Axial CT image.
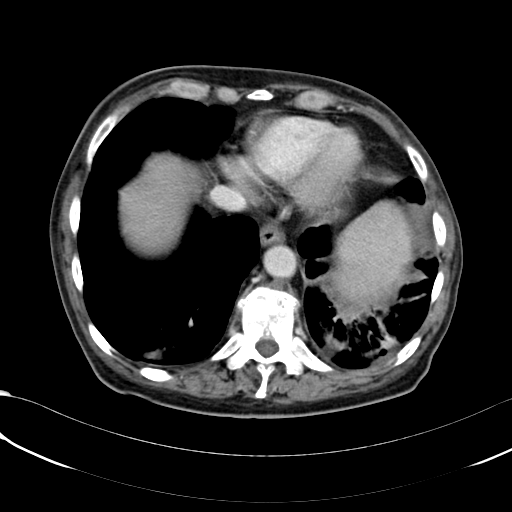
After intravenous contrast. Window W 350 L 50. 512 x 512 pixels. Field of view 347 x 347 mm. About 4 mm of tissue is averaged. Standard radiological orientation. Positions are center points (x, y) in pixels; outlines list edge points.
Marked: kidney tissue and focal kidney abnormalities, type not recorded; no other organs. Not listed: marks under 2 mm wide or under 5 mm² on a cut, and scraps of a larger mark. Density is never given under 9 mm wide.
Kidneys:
This slice is roughly 4 cm above the level of the kidneys and shows no kidney.